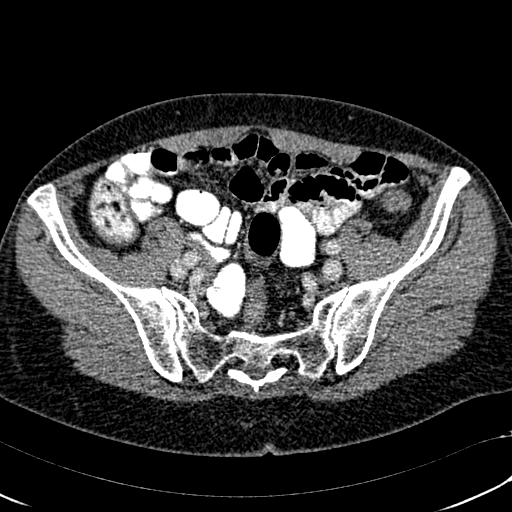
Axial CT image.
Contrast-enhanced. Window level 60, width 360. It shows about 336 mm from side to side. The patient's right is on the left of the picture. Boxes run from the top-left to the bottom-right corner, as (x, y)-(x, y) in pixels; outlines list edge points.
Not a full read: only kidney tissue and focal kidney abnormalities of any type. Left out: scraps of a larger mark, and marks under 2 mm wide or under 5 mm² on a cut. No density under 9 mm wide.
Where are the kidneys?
No kidney is on this slice, which lies about 9 cm below the level of the kidneys.
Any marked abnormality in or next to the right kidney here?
No.
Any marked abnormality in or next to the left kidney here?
No.